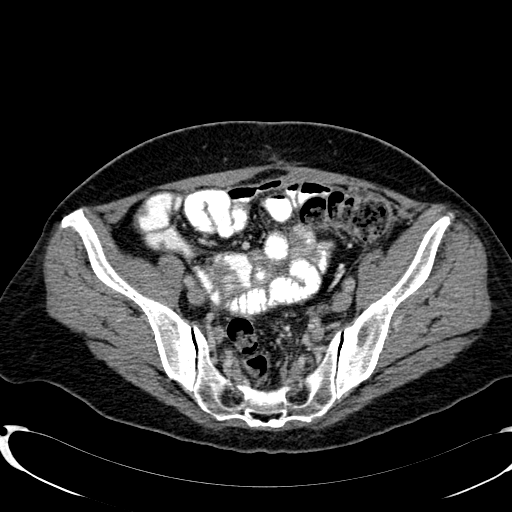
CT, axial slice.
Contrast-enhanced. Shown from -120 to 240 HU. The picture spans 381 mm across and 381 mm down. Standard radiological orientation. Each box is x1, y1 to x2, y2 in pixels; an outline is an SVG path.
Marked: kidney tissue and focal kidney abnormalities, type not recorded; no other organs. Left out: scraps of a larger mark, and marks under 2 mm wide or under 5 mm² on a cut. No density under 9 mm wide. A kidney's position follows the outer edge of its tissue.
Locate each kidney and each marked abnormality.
The slice lies below the level of the kidneys, by roughly 9 cm; no kidney tissue is cut.